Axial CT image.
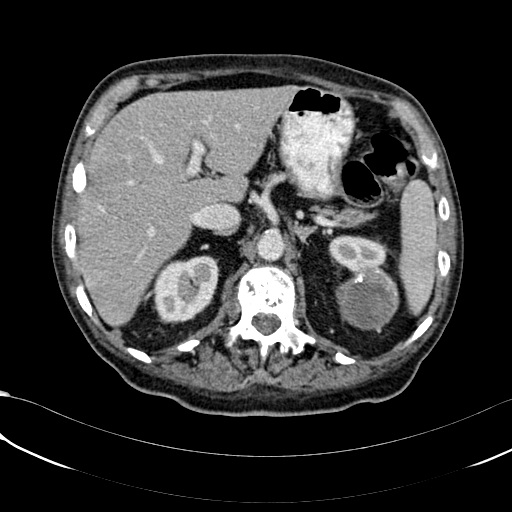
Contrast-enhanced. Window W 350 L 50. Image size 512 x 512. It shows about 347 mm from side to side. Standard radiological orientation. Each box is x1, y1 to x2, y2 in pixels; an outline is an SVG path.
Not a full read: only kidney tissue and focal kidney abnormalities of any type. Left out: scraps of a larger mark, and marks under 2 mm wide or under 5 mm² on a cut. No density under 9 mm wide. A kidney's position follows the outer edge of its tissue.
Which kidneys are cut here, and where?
Right kidney tissue: x1=153 y1=255 x2=220 y2=322, cut through its upper pole. Left kidney tissue: outline M338 238L366 239L367 241L379 243L380 245L384 246V263L379 267V269H369L362 272L357 276L352 269L344 266L343 264L338 263L333 258L331 254V243L333 239Z.
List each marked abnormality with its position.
Focal abnormality of the left kidney, 4.2 x 3.8 cm, outline M368 269L382 270L393 280L398 290L399 305L395 313L385 324L371 329H361L349 320L348 321L343 319L338 299V291L340 290V286L351 281L361 272Z; about 45 HU inside, darker than the nearby kidney tissue (about 135 HU).
No focal abnormality is recorded in the right kidney on this cut.